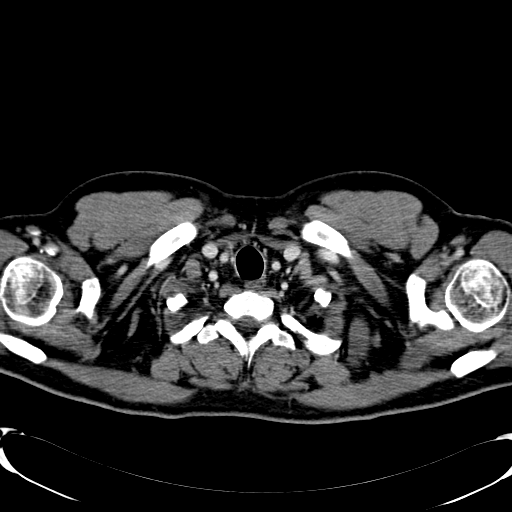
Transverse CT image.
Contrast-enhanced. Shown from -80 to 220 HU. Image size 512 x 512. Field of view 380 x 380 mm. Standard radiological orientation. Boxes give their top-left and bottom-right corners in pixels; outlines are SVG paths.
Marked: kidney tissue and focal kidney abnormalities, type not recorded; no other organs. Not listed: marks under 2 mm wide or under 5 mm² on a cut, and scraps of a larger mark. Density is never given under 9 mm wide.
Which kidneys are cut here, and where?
This slice is roughly 25 cm above the level of the kidneys and shows no kidney.
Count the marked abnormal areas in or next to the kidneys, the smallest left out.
None.